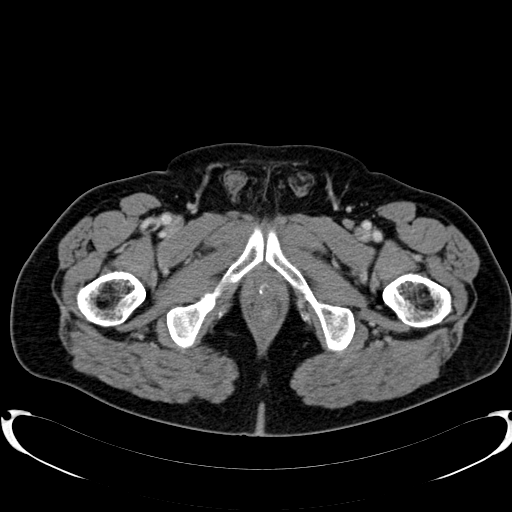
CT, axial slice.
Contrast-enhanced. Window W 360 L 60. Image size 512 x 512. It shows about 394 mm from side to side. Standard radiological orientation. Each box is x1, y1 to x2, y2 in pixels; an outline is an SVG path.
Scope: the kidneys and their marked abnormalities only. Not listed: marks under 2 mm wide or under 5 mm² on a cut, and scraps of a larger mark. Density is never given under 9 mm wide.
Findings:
No kidney is on this slice, which lies about 22 cm below the level of the kidneys.